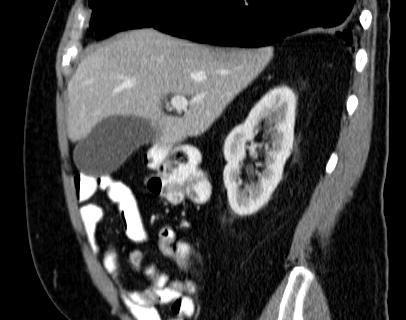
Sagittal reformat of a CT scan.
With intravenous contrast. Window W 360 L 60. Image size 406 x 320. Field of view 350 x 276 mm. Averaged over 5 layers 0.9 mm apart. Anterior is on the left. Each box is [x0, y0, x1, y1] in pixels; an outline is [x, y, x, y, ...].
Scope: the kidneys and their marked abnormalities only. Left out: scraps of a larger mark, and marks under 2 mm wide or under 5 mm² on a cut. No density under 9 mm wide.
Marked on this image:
Right kidney tissue: [222, 83, 298, 219].
No abnormality is recorded in the right kidney on this cut.